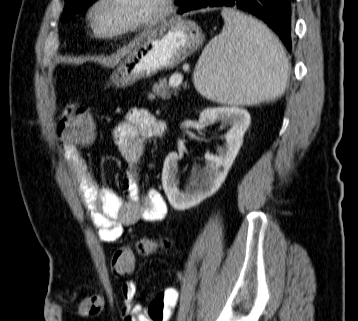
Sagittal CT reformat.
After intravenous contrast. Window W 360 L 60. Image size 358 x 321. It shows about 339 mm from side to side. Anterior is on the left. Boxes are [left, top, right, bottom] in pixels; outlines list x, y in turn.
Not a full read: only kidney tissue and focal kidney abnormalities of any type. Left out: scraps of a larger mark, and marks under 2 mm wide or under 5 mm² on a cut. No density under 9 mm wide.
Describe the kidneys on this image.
Left kidney tissue: outline [211, 107, 245, 109, 250, 115, 250, 124, 244, 136, 243, 143, 239, 153, 236, 156, 221, 187, 213, 194, 205, 198, 195, 207, 187, 211, 177, 211, 170, 204, 164, 190, 162, 183, 163, 166, 167, 157, 172, 152, 175, 152, 177, 154, 176, 176, 177, 183, 180, 189, 187, 190, 193, 195, 208, 192, 211, 180, 203, 168, 207, 163, 206, 154, 208, 152, 214, 154, 220, 147, 224, 145, 226, 141, 225, 135, 228, 130, 227, 127, 222, 127, 222, 122, 219, 119, 215, 122, 200, 122, 199, 120, 201, 113, 205, 109].
The left kidney has a focal lesion of 29 x 22 mm, lower pole, outline [194, 165, 200, 165, 212, 179, 208, 193, 200, 193, 198, 195, 191, 195, 186, 190, 186, 186, 191, 179, 191, 171]; mean about 20 HU, hypodense to the adjacent parenchyma (85 HU). 6 x 6 mm focal lesion of the left kidney, posterior interpolar region, at [217, 164, 226, 172].
Summary: two marked focal lesions, the largest 29 x 22 mm on the left.